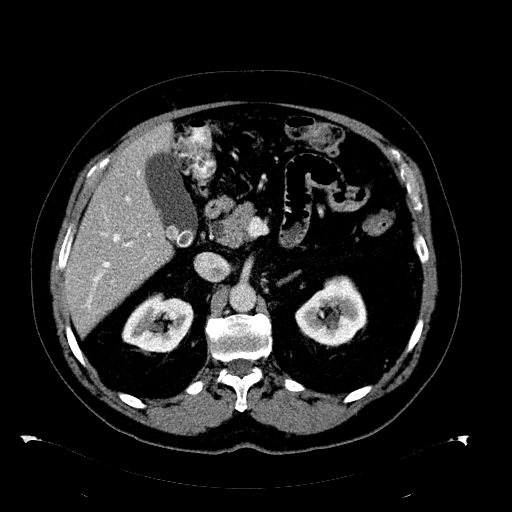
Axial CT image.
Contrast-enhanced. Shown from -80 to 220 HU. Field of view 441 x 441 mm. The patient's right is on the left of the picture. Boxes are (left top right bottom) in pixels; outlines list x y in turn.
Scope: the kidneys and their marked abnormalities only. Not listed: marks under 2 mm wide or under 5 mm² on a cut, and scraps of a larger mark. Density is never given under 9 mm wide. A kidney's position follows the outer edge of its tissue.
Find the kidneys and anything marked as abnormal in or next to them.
Right kidney tissue: outline (160 294 164 296 164 299 166 301 172 300 173 298 176 298 177 300 188 303 192 307 194 315 192 326 190 327 186 336 182 339 179 345 172 349 170 352 145 351 144 349 140 349 135 345 130 345 123 339 124 326 127 323 131 313 140 304 148 300 150 297). Left kidney tissue: outline (338 276 346 276 354 283 356 289 359 291 361 295 363 302 365 303 367 319 365 326 362 327 351 340 345 342 344 344 330 346 322 344 321 342 318 342 307 336 297 324 296 312 313 295 316 294 318 291 322 290 327 281 332 279 333 277).
No focal abnormality is marked in either kidney on this image.